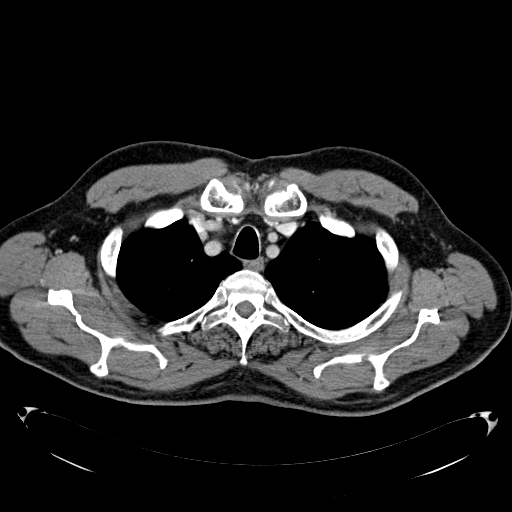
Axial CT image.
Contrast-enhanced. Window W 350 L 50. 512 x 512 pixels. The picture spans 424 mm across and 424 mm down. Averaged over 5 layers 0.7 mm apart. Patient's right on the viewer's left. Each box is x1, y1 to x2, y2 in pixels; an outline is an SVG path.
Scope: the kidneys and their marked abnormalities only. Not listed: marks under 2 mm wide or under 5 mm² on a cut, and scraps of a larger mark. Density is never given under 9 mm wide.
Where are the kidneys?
The slice lies above the level of the kidney, by about 24 cm; no kidney tissue is cut.
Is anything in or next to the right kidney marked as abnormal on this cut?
No.
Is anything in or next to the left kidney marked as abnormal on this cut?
No.